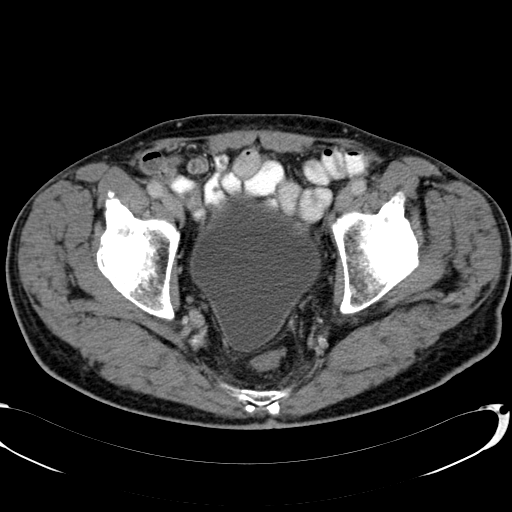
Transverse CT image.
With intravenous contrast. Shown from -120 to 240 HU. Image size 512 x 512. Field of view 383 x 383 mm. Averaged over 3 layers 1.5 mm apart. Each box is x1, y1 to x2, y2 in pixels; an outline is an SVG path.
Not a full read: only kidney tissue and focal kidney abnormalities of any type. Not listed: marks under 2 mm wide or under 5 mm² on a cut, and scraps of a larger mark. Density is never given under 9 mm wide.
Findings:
No kidney is on this slice, which lies about 8 cm below the level of the kidneys.